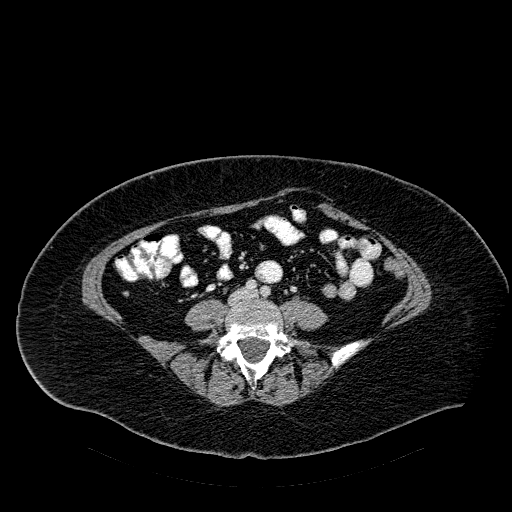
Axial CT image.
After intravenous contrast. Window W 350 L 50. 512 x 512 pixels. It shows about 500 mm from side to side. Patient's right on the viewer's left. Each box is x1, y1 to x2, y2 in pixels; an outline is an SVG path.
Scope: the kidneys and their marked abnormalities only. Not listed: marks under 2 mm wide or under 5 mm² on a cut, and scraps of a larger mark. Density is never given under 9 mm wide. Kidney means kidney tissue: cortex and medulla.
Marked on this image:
This slice is about 5 cm below the level of the kidneys and shows no kidney.